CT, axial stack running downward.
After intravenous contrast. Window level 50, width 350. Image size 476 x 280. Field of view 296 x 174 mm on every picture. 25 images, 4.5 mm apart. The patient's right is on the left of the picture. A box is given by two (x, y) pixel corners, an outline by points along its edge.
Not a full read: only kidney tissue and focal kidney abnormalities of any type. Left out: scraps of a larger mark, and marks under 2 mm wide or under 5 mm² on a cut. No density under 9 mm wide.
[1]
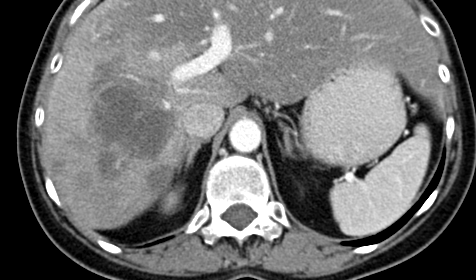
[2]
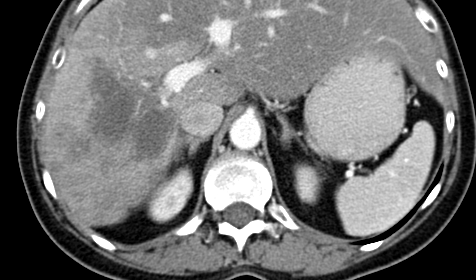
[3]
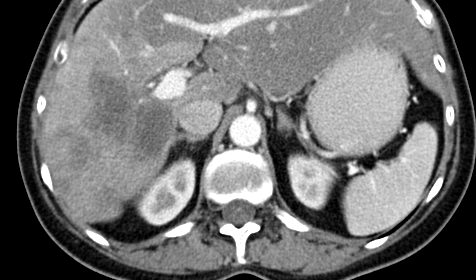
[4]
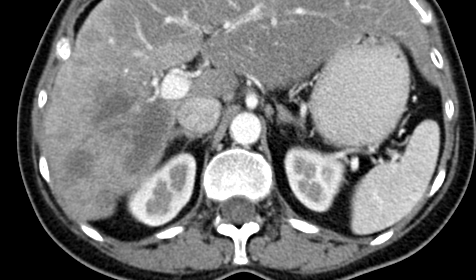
Left kidney: first seen on image 2. The right kidney comes into view on image 2. No focal abnormality is marked on images 1 to 4.
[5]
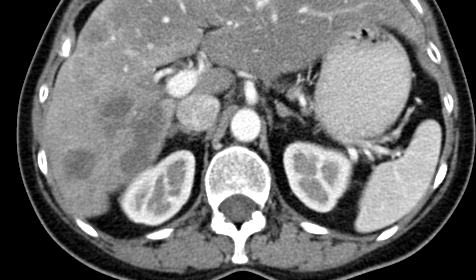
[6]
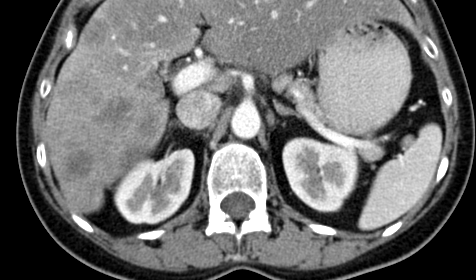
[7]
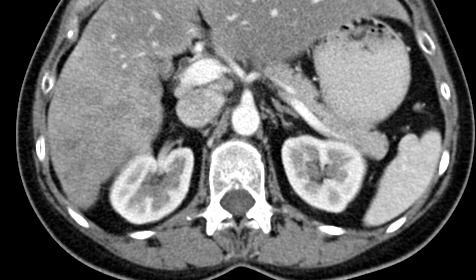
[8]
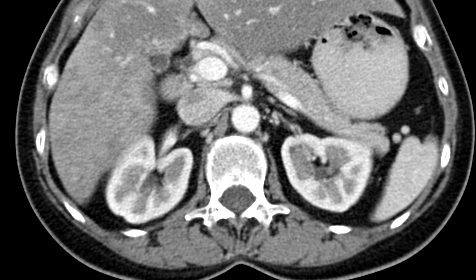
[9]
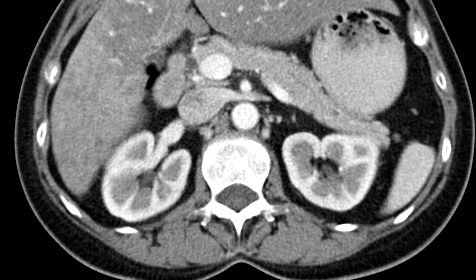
Image 5: right kidney (119, 148)-(198, 227) and left kidney (282, 140)-(353, 214). Images 5 to 9: no focal abnormality recorded.
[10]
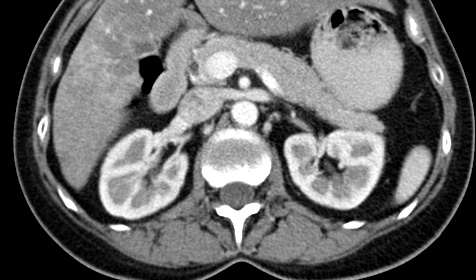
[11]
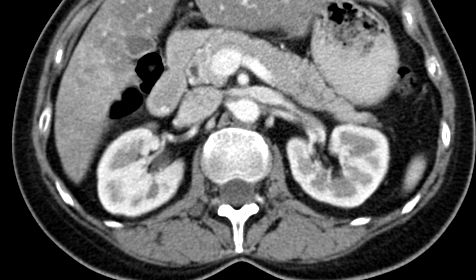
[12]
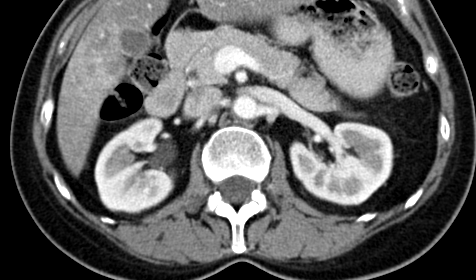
On image 10, right kidney (98, 128)-(189, 221) and left kidney (282, 128)-(385, 211). Images 10 to 12: no focal abnormality recorded.
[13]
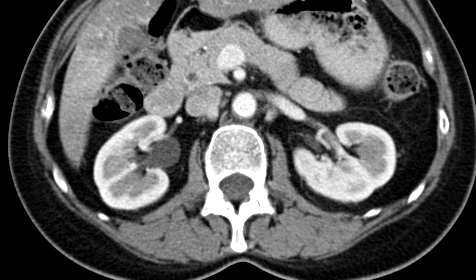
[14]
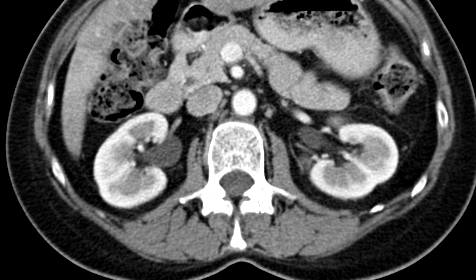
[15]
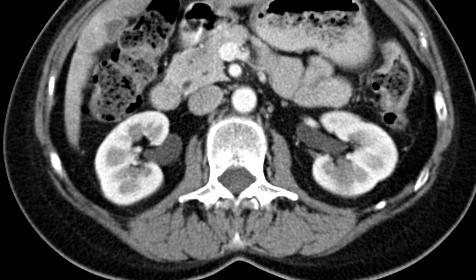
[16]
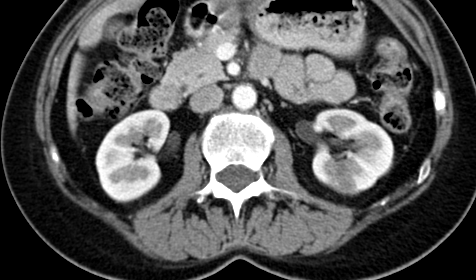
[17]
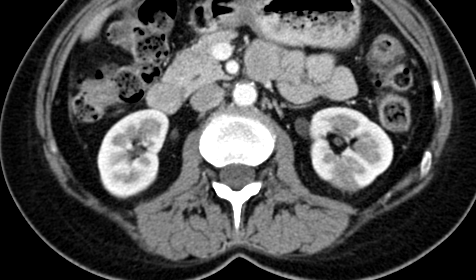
On image 13, right kidney (92, 113)-(172, 212) and left kidney (293, 120)-(398, 203). The left kidney shows a focal abnormality that goes on past image 17.
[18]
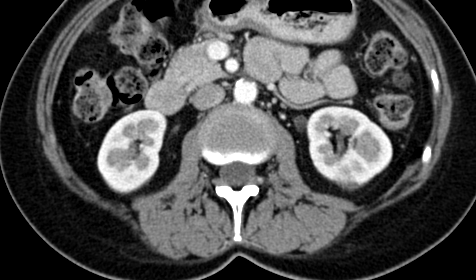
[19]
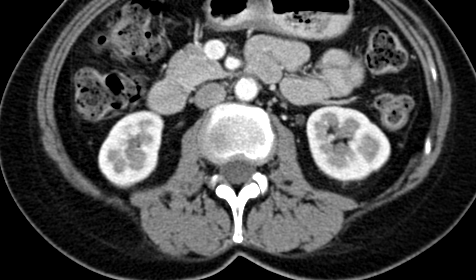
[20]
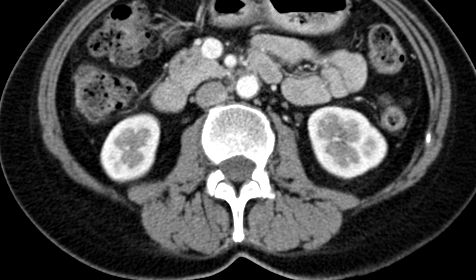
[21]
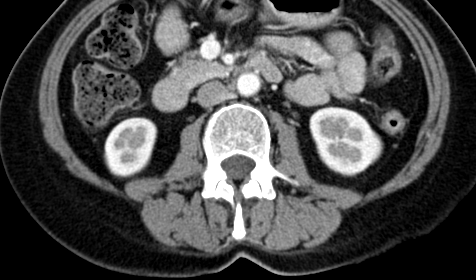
On image 19, right kidney (96, 110)-(165, 187) and left kidney (305, 104)-(392, 182). The left kidney has a focal abnormality of 20 by 13 mm, posterior mid portion, seen from image 15 to 18; on image 16 it is at outline (330, 174) (346, 174) (351, 176) (356, 185) (357, 190) (356, 194) (342, 194) (338, 193) (332, 189) (328, 180) (328, 176); about 75 HU inside, darker than the nearby kidney tissue (about 105 HU).
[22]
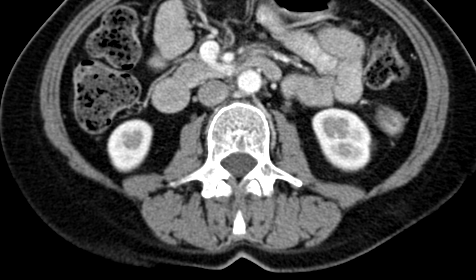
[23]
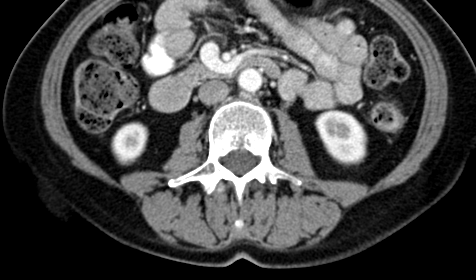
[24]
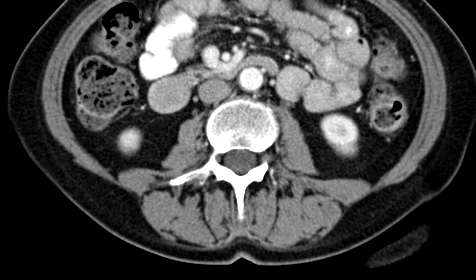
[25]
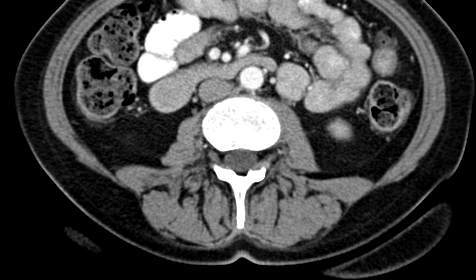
On image 22, right kidney (106, 118)-(155, 173) and left kidney (311, 106)-(373, 172). No focal abnormality is marked on images 22 to 25. Right kidney: last seen on image 24. The left kidney ends on image 25.
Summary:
The right kidney measures about 12 cm from pole to pole (tissue volume about 140 mL), with no marked focal abnormalities.
Left kidney: about 11.5 cm long, about 150 mL of kidney tissue, one marked focal abnormality.